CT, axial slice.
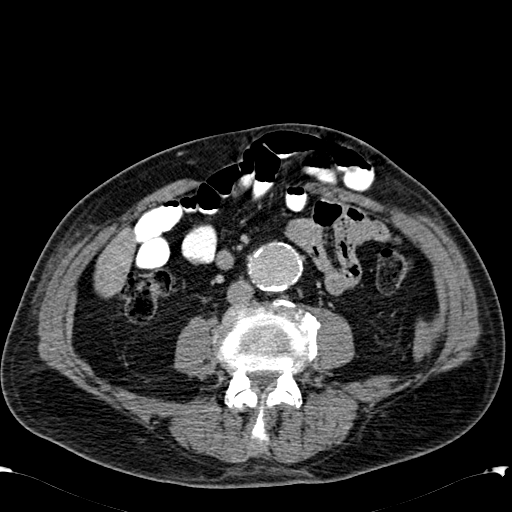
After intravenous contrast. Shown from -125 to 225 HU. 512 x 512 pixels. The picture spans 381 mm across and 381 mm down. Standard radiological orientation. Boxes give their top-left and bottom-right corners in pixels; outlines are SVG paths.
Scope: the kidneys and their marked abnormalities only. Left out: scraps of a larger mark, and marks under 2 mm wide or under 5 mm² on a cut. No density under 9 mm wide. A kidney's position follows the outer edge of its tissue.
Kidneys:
This slice is less than 3 cm below the level of the kidneys and shows no kidney.